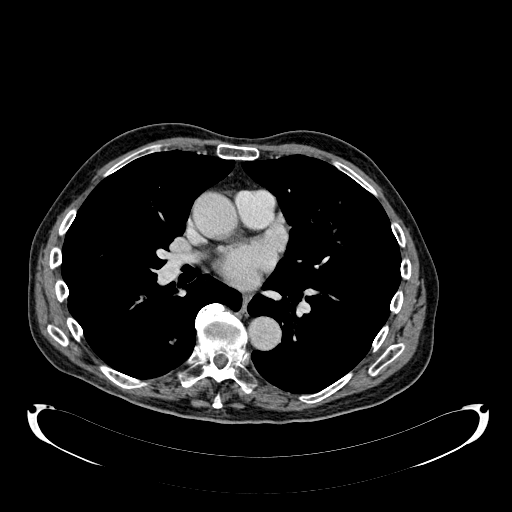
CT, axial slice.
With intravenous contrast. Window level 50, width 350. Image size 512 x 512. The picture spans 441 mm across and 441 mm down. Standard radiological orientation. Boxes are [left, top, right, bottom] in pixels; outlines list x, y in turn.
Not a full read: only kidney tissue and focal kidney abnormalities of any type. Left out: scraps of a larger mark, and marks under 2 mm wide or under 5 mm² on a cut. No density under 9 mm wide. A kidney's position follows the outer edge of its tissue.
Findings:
No kidney is on this slice, which lies about 12 cm above the level of the kidneys.